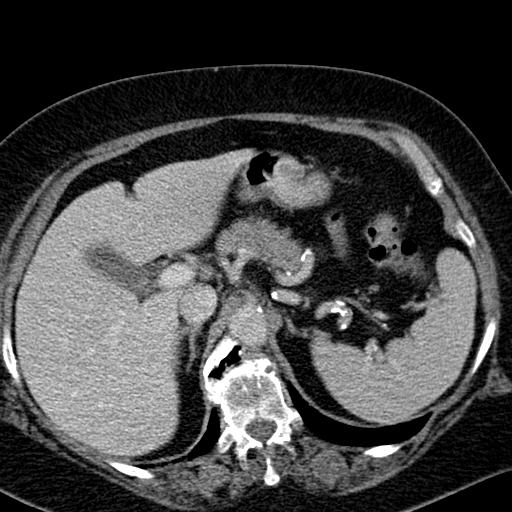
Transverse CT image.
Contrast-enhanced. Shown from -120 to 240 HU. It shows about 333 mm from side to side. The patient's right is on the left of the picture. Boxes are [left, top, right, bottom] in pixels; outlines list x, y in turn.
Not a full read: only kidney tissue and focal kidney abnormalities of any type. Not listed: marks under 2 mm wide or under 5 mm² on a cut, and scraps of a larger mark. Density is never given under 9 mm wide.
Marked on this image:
This slice is less than 3 cm above the level of the kidneys and shows no kidney.